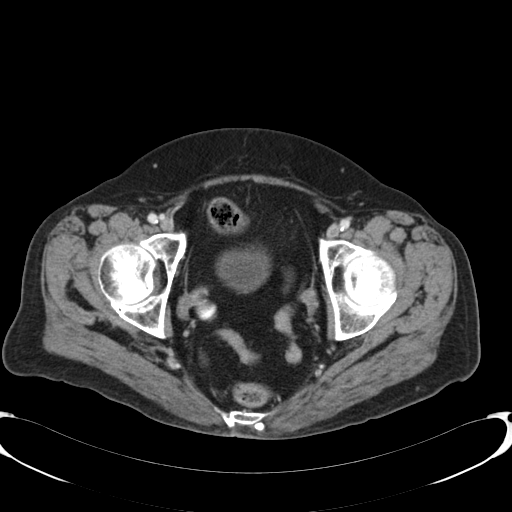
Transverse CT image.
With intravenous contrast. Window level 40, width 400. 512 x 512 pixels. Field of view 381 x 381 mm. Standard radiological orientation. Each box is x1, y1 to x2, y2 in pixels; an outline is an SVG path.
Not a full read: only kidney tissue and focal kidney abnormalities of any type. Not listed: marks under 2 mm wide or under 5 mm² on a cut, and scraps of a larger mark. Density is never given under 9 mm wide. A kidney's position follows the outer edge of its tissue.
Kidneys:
This slice is about 12 cm below the level of the kidney and shows no kidney.